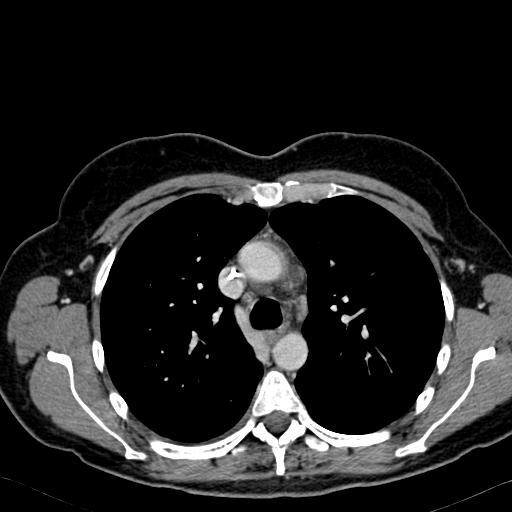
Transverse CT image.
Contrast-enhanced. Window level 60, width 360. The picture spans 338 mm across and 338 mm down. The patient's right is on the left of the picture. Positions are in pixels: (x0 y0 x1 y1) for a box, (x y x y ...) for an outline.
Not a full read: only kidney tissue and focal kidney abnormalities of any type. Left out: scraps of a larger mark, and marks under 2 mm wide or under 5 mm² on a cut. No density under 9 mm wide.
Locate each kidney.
No kidney is on this slice, which lies about 15 cm above the level of the kidneys.
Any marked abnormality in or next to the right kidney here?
No.
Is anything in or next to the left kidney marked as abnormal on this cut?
No.